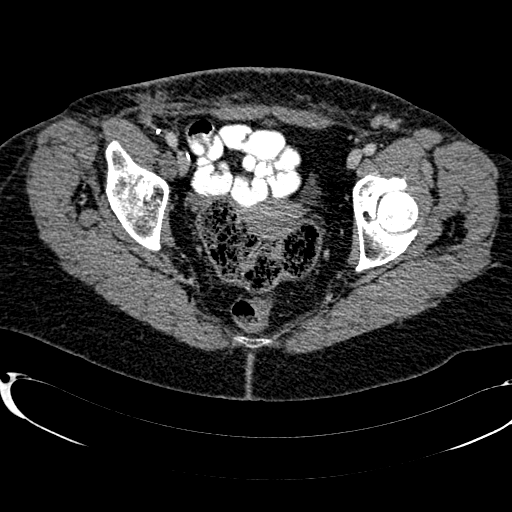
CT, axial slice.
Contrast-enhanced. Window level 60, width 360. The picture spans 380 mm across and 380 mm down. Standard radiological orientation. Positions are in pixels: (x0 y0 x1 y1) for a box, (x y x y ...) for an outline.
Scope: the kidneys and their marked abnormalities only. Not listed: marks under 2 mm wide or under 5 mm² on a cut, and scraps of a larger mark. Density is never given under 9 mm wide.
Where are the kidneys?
The slice lies below the level of the kidneys, by about 11 cm; no kidney tissue is cut.
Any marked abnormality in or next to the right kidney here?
No.
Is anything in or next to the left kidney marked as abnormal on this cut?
No.